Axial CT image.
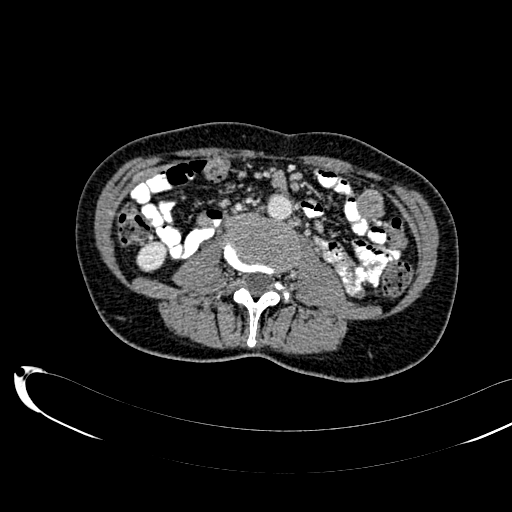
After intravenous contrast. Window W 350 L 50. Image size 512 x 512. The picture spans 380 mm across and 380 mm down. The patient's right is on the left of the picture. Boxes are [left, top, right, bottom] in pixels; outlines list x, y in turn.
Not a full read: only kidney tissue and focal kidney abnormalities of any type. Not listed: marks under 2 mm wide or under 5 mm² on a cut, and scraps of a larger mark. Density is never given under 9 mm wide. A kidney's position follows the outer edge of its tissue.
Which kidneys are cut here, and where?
Right kidney tissue: [135, 241, 168, 273]; the slice crosses its lower pole. The left kidney is not seen on this cut.
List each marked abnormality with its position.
The right kidney shows no marked abnormality here.